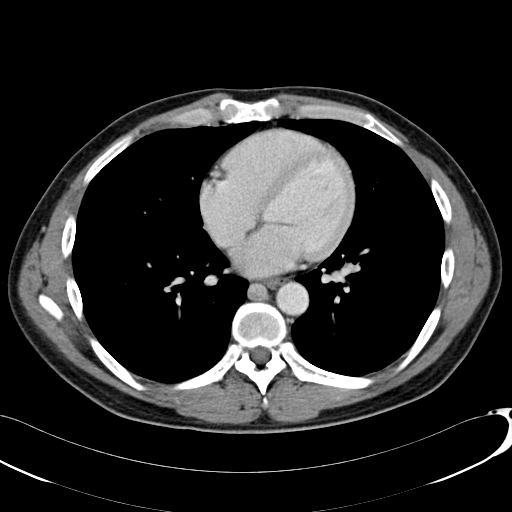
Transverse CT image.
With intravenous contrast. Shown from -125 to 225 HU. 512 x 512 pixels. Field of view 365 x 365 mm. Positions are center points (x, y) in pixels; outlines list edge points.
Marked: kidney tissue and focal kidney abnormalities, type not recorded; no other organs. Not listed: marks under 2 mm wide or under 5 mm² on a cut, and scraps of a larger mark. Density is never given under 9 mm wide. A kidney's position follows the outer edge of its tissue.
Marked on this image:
No kidney is on this slice, which lies about 11 cm above the level of the kidneys.